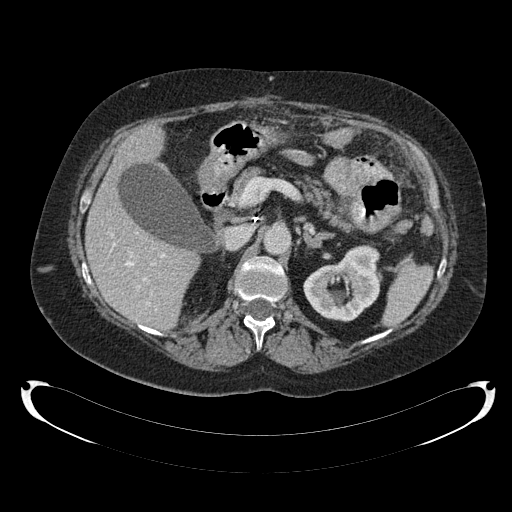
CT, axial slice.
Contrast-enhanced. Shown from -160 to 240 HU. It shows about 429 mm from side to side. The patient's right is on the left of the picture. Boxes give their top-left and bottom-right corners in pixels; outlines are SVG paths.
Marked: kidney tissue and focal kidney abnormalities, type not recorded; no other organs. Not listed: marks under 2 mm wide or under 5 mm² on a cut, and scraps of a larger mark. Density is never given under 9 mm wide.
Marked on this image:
There is no right kidney. The left renal parenchyma is at x1=302 y1=244 x2=383 y2=323.